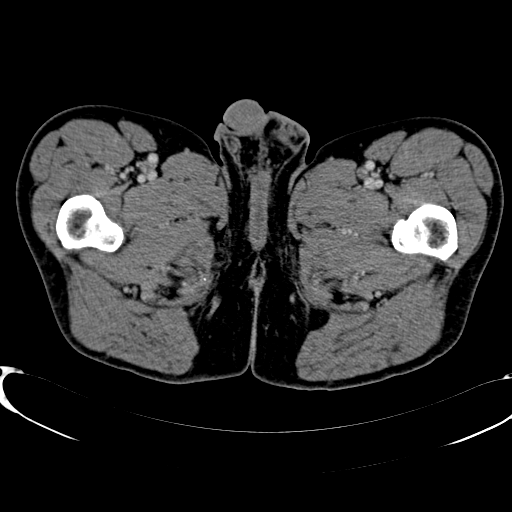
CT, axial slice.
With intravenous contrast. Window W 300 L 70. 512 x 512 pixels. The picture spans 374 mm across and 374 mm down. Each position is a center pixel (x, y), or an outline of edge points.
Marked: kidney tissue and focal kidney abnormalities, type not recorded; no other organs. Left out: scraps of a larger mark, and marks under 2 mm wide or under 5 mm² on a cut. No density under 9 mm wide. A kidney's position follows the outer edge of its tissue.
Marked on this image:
The slice lies below the level of the kidneys, by about 27 cm; no kidney tissue is cut.